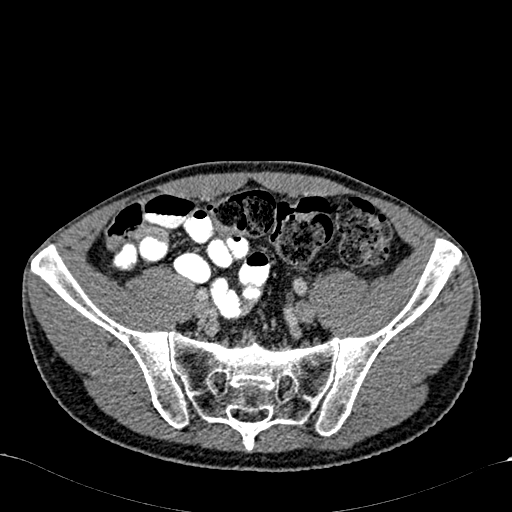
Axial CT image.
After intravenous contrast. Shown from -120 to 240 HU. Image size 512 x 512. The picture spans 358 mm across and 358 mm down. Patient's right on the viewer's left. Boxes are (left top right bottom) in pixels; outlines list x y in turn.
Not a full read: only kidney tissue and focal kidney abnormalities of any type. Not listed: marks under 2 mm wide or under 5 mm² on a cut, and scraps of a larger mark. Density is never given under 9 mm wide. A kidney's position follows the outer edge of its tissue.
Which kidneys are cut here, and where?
This slice is roughly 8 cm below the level of the kidney and shows no kidney.
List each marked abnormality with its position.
None.